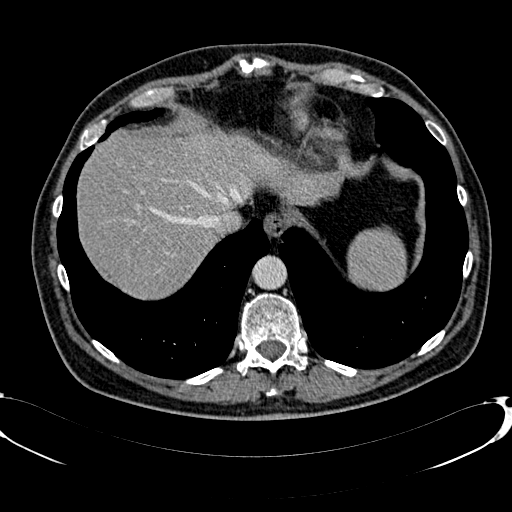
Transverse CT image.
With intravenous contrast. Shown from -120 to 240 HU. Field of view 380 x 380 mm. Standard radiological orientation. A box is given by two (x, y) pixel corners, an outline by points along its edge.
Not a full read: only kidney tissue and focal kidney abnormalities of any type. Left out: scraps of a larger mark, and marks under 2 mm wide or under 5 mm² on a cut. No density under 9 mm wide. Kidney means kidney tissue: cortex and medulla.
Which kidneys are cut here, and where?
This slice is less than 3 cm above the level of the kidneys and shows no kidney.
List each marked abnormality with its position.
None.